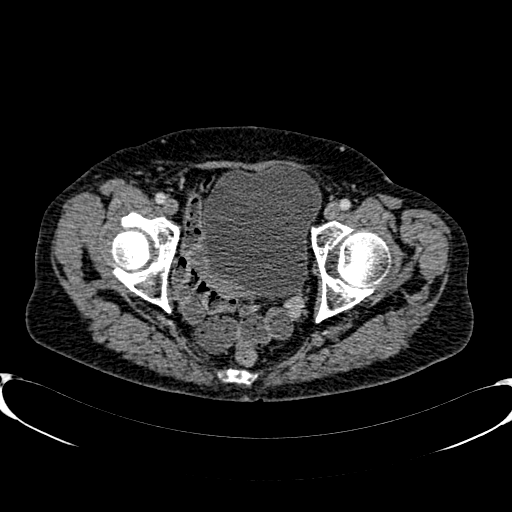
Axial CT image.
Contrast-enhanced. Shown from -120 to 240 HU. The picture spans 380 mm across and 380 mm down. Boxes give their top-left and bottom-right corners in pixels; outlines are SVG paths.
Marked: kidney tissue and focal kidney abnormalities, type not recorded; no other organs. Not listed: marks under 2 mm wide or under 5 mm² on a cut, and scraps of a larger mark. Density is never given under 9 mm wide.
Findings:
The slice lies below the level of the kidney, by roughly 12 cm; no kidney tissue is cut.